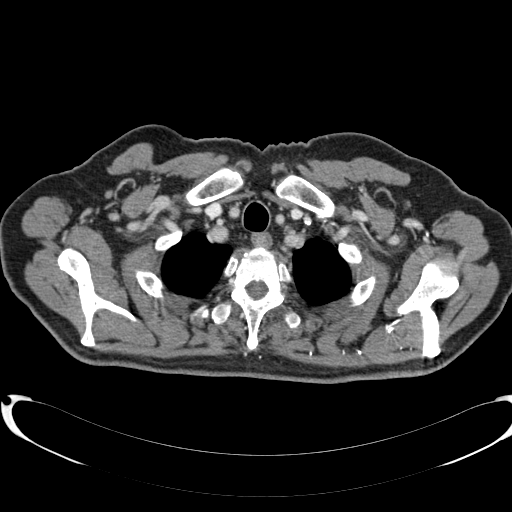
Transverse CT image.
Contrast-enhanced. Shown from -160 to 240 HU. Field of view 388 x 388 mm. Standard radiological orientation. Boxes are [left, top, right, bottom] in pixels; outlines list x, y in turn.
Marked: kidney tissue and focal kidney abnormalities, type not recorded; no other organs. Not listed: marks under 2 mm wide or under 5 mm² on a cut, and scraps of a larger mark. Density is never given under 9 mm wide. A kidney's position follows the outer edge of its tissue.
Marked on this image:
No kidney is on this slice, which lies roughly 27 cm above the level of the kidneys.